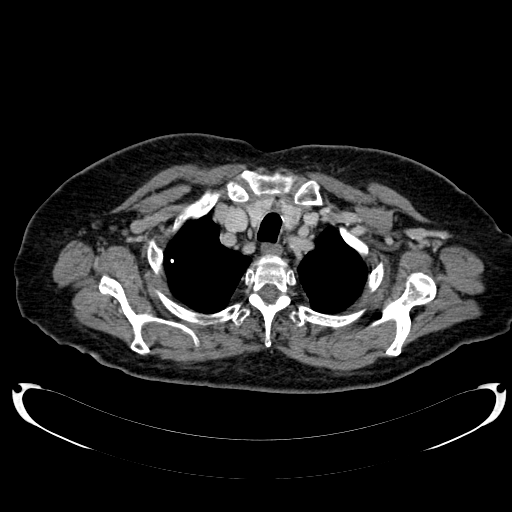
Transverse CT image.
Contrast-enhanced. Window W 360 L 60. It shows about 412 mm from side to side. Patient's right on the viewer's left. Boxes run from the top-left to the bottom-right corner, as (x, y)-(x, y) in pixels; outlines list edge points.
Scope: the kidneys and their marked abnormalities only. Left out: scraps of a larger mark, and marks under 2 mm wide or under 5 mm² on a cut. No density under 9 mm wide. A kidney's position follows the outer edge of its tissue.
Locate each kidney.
The slice lies above the level of the kidneys, by roughly 23 cm; no kidney tissue is cut.
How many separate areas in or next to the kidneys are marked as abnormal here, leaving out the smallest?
None.